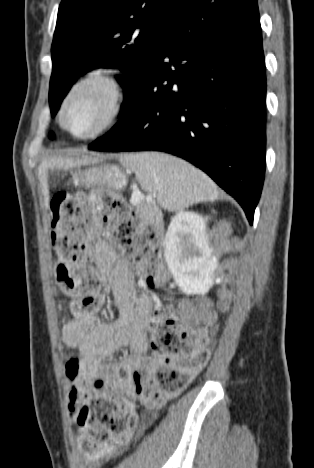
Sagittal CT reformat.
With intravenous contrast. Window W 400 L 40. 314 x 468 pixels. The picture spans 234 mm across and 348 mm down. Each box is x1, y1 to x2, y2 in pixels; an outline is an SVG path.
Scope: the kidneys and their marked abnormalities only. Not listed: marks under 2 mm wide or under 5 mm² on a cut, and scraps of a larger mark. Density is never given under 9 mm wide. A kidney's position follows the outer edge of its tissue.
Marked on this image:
Left kidney tissue: outline M179 212H195L201 218H207L204 221L205 229L208 232L207 236L212 240L210 245L212 250H211L215 252L217 254V257L220 259V262L218 263L215 270L212 273V286L207 292H204L202 294H185L182 292L181 289L177 286L173 273L170 270L169 263L166 259V236L170 224L173 220L172 218L176 216Z.
The left kidney has a focal lesion of 64 x 36 mm, posterior part, outline M229 258H238L234 264L236 268H235L237 270V275L231 286L234 292H231L229 294L233 297L230 304V307L232 310L230 312L231 314L219 315L218 316L220 318L216 320L218 321L216 323L219 326L208 327L200 323L192 327H186L181 322L183 318L179 314H177L179 312L177 309L183 304L179 302L180 299L184 296H189L191 298H194L196 296H208L212 302L205 303V304H217V301L221 299L218 291L228 288L230 286L228 284L220 286L217 282L219 278L217 274L220 271V268L218 264L221 260H227Z; average density 55 HU, lower than the kidney tissue beside it (about 160 HU).
The left kidney has a focal lesion of 32 x 27 mm, outline M223 220L227 222H230L229 225L231 226L232 231L231 232L234 236H240L244 240H246L245 244L246 247L244 249L245 253L243 255L224 254L221 258H217V255L211 251L212 249L210 244L212 242V241L210 238L207 237L208 233L207 230H211L213 228H215L217 226V224H219Z; attenuation near 60 HU, hypodense to the adjacent parenchyma (155 HU).